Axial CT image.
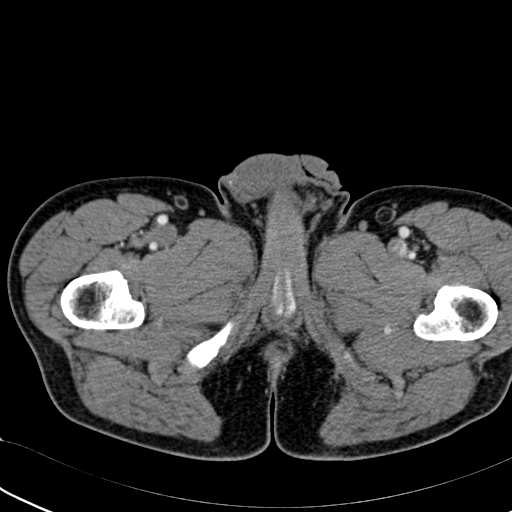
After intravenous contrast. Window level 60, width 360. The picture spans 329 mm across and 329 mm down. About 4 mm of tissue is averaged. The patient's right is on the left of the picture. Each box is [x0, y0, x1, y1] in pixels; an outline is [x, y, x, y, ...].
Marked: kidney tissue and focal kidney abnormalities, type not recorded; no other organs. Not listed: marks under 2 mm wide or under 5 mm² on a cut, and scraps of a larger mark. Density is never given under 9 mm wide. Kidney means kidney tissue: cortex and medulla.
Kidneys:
The slice lies below the level of the kidney, by about 25 cm; no kidney tissue is cut.